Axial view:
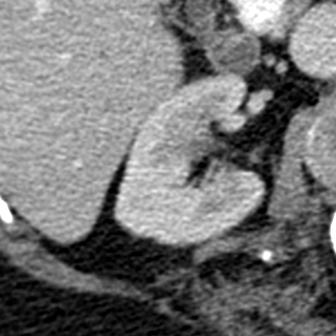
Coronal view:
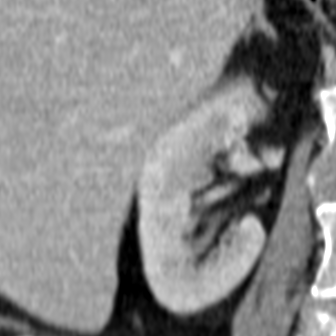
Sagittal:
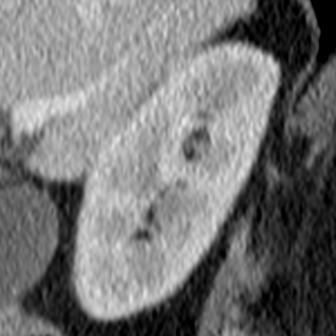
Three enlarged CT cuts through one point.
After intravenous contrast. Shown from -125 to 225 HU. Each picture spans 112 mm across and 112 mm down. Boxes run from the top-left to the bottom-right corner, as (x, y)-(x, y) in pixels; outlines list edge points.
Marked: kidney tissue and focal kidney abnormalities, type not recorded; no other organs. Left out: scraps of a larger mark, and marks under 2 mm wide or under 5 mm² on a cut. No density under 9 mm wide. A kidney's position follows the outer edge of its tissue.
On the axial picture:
Right kidney tissue: outline (225, 74) (240, 77) (247, 88) (245, 100) (238, 107) (235, 114) (215, 119) (202, 127) (204, 145) (191, 154) (189, 160) (189, 169) (191, 171) (189, 184) (195, 190) (199, 190) (205, 186) (209, 186) (216, 177) (220, 175) (230, 174) (234, 170) (251, 170) (255, 172) (265, 184) (265, 194) (263, 198) (256, 208) (246, 215) (239, 224) (233, 228) (229, 228) (224, 235) (192, 242) (184, 246) (171, 246) (126, 230) (117, 218) (117, 198) (122, 188) (122, 177) (126, 169) (126, 162) (131, 154) (133, 144) (138, 134) (151, 117) (151, 114) (164, 101) (168, 100) (191, 83) (198, 83) (208, 78) (223, 76), at the level of its mid portion.
No focal abnormality is marked in the right kidney on this image.
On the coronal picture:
Right kidney tissue: outline (246, 80) (264, 101) (265, 116) (262, 121) (258, 121) (252, 125) (250, 134) (231, 154) (216, 155) (214, 157) (211, 168) (200, 189) (193, 193) (193, 203) (191, 206) (197, 218) (197, 223) (192, 237) (204, 246) (203, 251) (196, 259) (196, 264) (198, 266) (204, 266) (206, 264) (205, 260) (224, 242) (231, 228) (244, 217) (254, 217) (258, 219) (264, 232) (263, 244) (250, 270) (228, 297) (213, 306) (203, 307) (189, 315) (177, 315) (162, 306) (150, 288) (144, 271) (141, 238) (138, 228) (138, 186) (141, 180) (142, 169) (147, 155) (156, 142) (197, 105) (211, 94) (221, 89) (226, 83).
No focal abnormality is marked in the right kidney on this image.
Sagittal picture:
Right kidney tissue: outline (219, 42) (240, 43) (262, 51) (272, 56) (279, 66) (279, 85) (273, 97) (266, 130) (259, 145) (257, 157) (246, 178) (243, 188) (232, 206) (232, 211) (221, 224) (217, 231) (216, 238) (204, 256) (192, 269) (186, 283) (180, 285) (169, 298) (146, 308) (134, 316) (125, 316) (116, 321) (97, 320) (81, 307) (72, 285) (78, 216) (85, 187) (92, 173) (96, 156) (112, 142) (116, 134) (147, 102) (155, 92) (159, 83) (179, 66).
No focal abnormality is marked in the right kidney on this image.